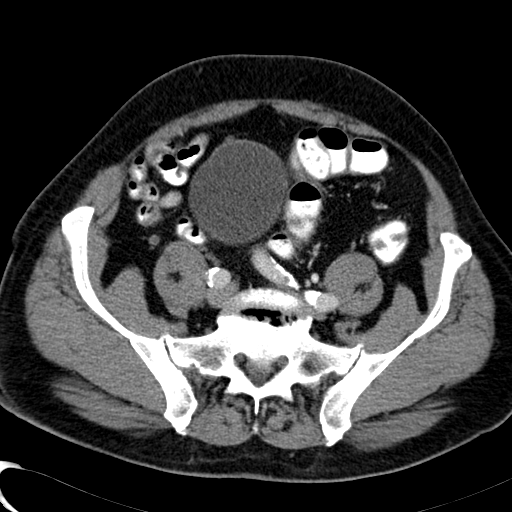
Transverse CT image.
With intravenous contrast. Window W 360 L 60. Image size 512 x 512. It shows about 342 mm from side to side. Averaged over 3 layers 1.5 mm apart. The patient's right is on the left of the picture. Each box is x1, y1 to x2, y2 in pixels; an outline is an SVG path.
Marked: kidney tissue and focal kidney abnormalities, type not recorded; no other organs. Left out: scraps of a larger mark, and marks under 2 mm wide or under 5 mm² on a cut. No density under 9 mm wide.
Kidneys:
The slice lies below the level of the kidneys, by roughly 6 cm; no kidney tissue is cut.